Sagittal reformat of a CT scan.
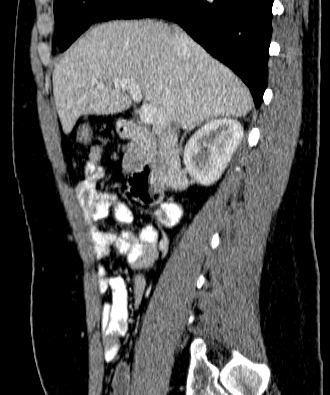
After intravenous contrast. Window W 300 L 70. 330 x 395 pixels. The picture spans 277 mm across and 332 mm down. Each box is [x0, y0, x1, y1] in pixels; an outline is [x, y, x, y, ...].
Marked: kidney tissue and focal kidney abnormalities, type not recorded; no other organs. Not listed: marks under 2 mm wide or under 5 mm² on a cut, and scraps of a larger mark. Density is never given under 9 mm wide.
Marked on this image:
Right kidney tissue: outline [216, 120, 239, 121, 242, 130, 242, 137, 230, 163, 226, 167, 217, 182, 212, 186, 200, 186, 193, 182, 188, 175, 186, 167, 183, 163, 183, 155, 188, 141, 194, 134, 207, 123].
No focal abnormality is marked in the right kidney on this image.